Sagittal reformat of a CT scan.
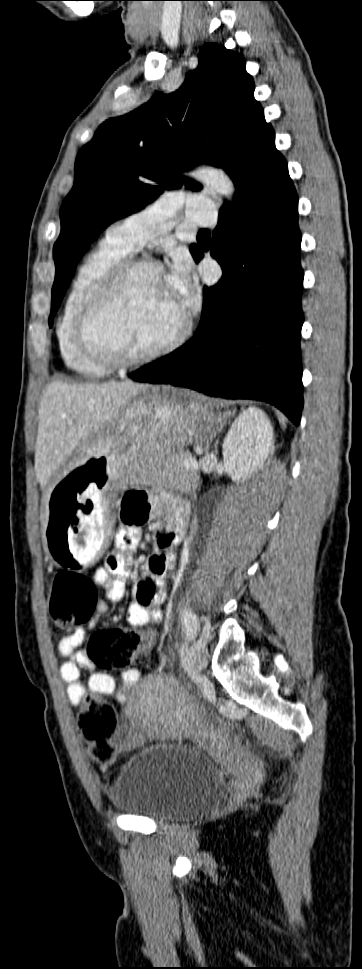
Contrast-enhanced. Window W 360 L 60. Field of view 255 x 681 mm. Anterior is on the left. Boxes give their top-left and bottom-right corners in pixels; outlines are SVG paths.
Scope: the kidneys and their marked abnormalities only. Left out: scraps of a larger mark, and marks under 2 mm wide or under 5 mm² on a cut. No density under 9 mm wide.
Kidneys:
Left kidney tissue: x1=222 y1=405 x2=277 y2=482.
No lesion is recorded in the left kidney on this cut.